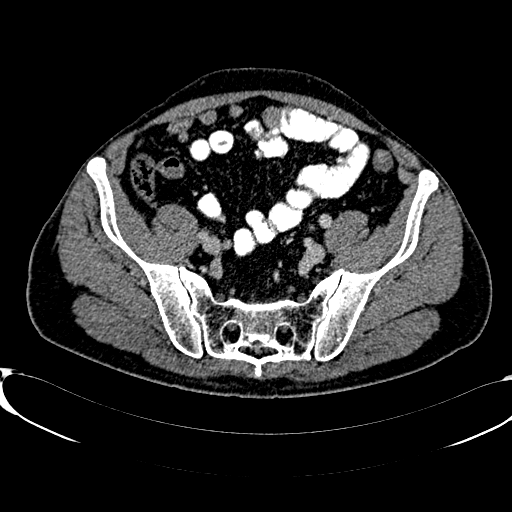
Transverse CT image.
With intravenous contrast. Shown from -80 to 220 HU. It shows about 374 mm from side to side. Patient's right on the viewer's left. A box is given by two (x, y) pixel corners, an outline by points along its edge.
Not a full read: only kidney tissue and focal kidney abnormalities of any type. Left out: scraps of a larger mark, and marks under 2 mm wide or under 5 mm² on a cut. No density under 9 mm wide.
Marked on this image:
The slice lies below the level of the kidneys, by about 10 cm; no kidney tissue is cut.